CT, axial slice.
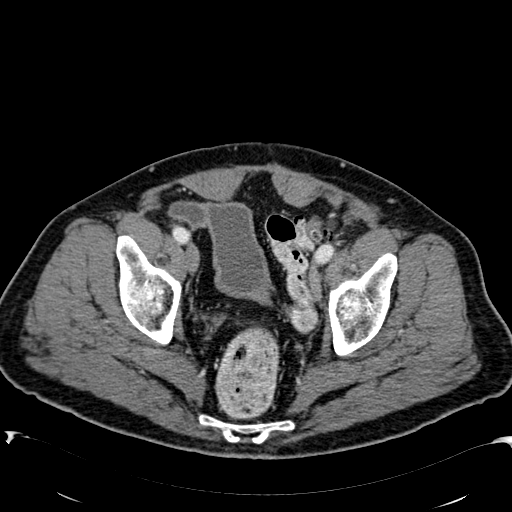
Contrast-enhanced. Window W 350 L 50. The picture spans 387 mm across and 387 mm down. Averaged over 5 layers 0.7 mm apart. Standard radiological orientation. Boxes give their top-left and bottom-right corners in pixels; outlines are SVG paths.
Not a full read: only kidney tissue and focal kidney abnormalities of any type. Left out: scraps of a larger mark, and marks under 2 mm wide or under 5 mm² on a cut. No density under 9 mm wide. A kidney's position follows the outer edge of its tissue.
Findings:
The slice lies below the level of the kidneys, by about 15 cm; no kidney tissue is cut.